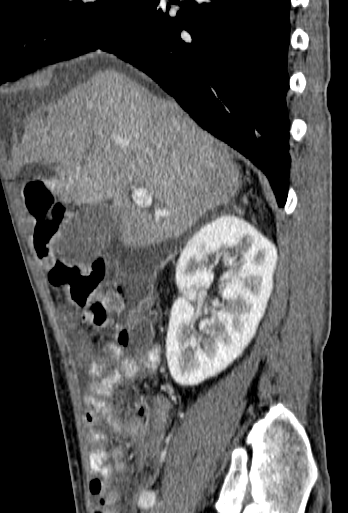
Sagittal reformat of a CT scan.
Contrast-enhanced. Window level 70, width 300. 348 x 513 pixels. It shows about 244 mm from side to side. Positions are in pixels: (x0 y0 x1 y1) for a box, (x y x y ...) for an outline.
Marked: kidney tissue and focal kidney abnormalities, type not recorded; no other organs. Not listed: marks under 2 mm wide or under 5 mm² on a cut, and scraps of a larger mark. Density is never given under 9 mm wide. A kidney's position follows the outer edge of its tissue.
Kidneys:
Right kidney tissue: outline (222 214 229 214 230 216 239 216 245 222 249 223 252 227 259 231 260 234 269 240 274 247 276 251 276 257 273 271 273 286 271 288 270 297 267 301 267 306 264 310 264 314 261 318 261 321 257 327 256 333 247 347 241 353 241 355 234 360 232 364 230 364 216 376 210 377 194 387 182 387 178 385 173 379 166 357 166 340 169 319 172 315 173 304 179 296 179 290 176 285 177 265 183 250 189 242 189 240 196 234 201 227 204 227 207 223 212 222 215 218 219 218).
No focal abnormality is marked in the right kidney on this image.